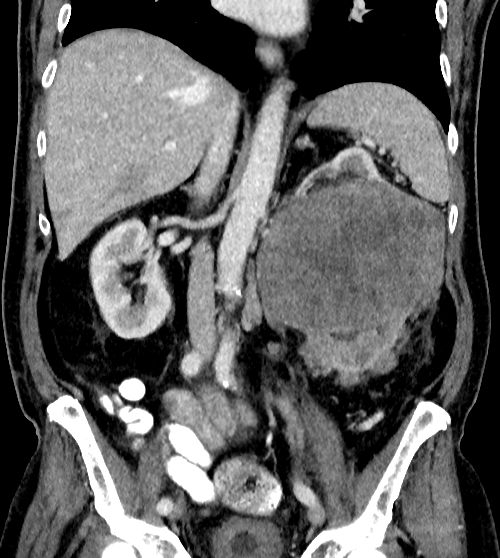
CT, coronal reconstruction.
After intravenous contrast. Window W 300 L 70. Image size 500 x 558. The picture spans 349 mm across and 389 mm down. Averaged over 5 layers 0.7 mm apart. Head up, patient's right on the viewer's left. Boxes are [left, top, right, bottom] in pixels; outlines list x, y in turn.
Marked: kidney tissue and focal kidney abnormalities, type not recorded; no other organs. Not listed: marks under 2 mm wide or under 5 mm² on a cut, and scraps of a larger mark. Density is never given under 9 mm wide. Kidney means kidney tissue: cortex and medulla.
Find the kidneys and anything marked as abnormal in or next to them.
Right kidney tissue: outline [135, 219, 141, 221, 148, 237, 148, 247, 145, 252, 148, 259, 142, 260, 131, 265, 125, 265, 123, 267, 122, 272, 124, 285, 131, 294, 132, 303, 137, 305, 145, 296, 145, 280, 150, 278, 155, 272, 168, 282, 168, 289, 171, 295, 172, 305, 166, 320, 156, 332, 144, 339, 123, 339, 112, 331, 102, 315, 94, 294, 91, 276, 91, 258, 94, 249, 100, 240, 109, 231, 126, 221]. Left kidney tissue: outline [354, 145, 369, 152, 373, 157, 376, 167, 383, 175, 383, 178, 355, 179, 353, 182, 350, 182, 345, 187, 327, 188, 319, 192, 310, 193, 300, 197, 293, 196, 301, 182, 312, 170, 321, 164, 329, 161, 339, 154, 342, 150].
- 14.6 x 12.9 cm abnormality of the left kidney, outline [371, 177, 383, 178, 389, 181, 403, 193, 415, 196, 438, 208, 446, 222, 444, 248, 444, 277, 441, 281, 438, 295, 431, 307, 420, 312, 418, 316, 409, 317, 405, 322, 408, 328, 408, 337, 402, 340, 393, 349, 391, 352, 395, 356, 397, 361, 395, 367, 385, 374, 376, 373, 371, 370, 363, 371, 360, 376, 360, 377, 362, 378, 361, 382, 345, 384, 337, 380, 340, 376, 340, 375, 336, 371, 333, 371, 324, 375, 315, 375, 310, 372, 311, 369, 304, 355, 307, 338, 307, 336, 305, 334, 297, 332, 288, 326, 269, 324, 262, 296, 262, 285, 260, 282, 260, 250, 263, 247, 272, 229, 270, 226, 271, 218, 274, 214, 281, 214, 286, 207, 286, 204, 284, 203, 285, 199, 290, 197, 299, 197, 313, 192, 318, 192, 326, 188, 344, 187, 349, 182, 352, 182, 354, 179]; attenuation near 55 HU.
No focal abnormality is marked in the right kidney on this image.